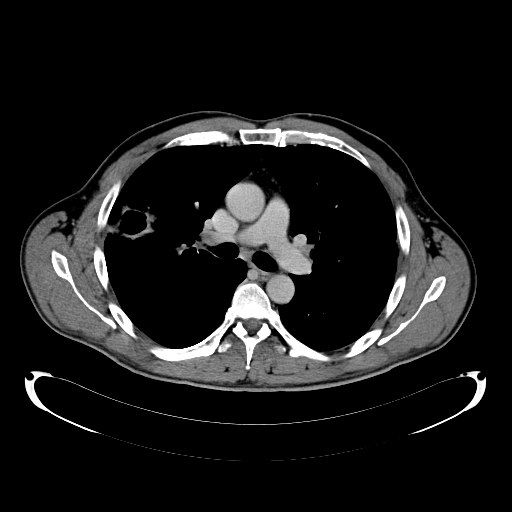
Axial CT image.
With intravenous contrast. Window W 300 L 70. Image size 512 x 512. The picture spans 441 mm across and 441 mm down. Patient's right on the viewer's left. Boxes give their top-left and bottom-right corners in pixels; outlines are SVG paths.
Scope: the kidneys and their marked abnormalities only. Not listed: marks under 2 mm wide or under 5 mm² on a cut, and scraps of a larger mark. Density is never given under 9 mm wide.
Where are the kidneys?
No kidney is on this slice, which lies roughly 18 cm above the level of the kidneys.
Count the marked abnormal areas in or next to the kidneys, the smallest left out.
None.